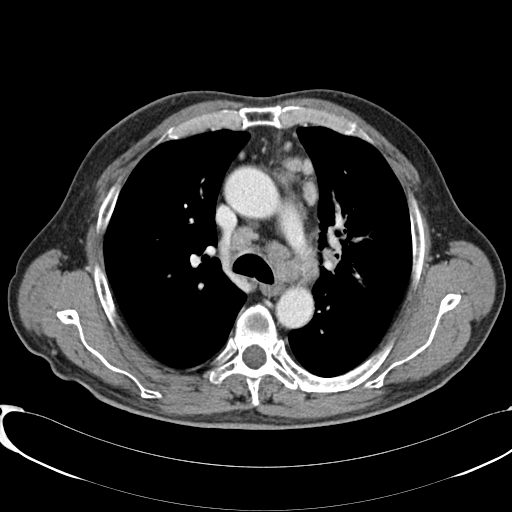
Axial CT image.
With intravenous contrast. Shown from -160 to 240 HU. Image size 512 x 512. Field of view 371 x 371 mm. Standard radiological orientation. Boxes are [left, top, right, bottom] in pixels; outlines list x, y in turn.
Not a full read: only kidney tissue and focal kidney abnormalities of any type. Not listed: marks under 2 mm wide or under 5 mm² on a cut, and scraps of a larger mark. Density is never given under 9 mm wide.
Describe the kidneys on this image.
This slice is about 16 cm above the level of the kidneys and shows no kidney.